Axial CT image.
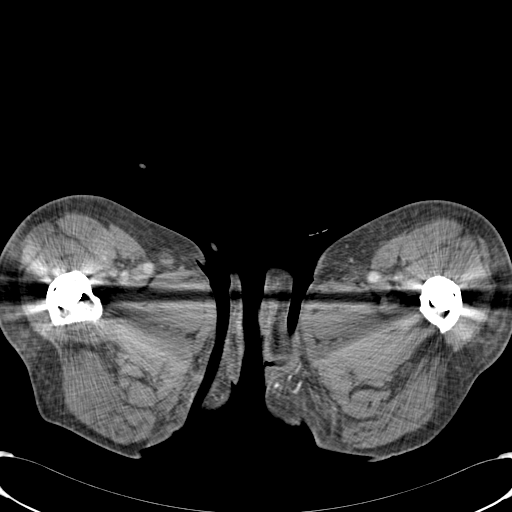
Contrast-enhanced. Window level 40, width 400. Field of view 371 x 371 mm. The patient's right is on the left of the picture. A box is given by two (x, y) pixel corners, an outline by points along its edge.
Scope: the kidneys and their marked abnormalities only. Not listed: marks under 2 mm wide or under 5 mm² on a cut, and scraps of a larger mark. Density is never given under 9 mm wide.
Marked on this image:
The slice lies below the level of the kidneys, by about 24 cm; no kidney tissue is cut.